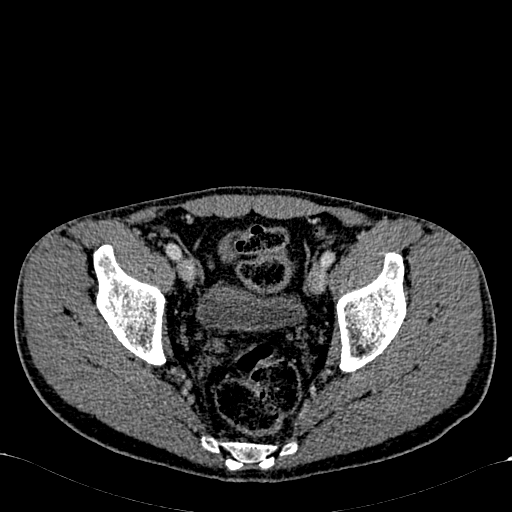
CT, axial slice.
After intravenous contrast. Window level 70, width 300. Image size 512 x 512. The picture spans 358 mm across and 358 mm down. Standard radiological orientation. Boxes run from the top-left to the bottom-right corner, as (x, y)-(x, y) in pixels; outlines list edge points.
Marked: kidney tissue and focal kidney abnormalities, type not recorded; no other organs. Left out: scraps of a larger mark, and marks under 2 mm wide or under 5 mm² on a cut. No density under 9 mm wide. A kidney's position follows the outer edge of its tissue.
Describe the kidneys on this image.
The slice lies below the level of the kidney, by about 13 cm; no kidney tissue is cut.